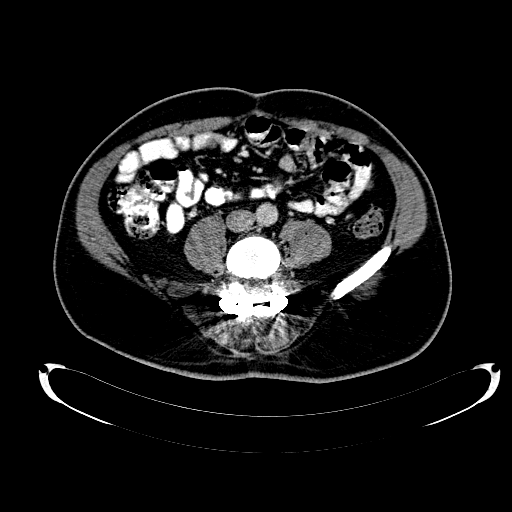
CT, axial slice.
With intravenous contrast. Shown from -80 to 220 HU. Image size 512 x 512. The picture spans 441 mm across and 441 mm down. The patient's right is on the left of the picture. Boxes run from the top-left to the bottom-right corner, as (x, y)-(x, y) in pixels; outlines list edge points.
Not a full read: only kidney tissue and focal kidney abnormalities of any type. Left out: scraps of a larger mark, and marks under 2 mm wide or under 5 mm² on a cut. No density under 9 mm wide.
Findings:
No kidney is on this slice, which lies roughly 3 cm below the level of the kidneys.